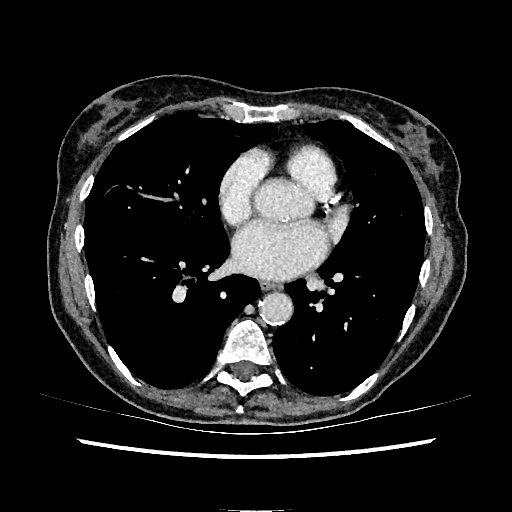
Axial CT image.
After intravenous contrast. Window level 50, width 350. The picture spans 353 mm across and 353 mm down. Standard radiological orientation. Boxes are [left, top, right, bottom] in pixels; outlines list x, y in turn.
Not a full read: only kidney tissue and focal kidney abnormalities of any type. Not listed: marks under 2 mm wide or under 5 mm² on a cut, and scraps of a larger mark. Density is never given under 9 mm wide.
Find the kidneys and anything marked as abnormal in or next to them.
This slice is roughly 11 cm above the level of the kidneys and shows no kidney.